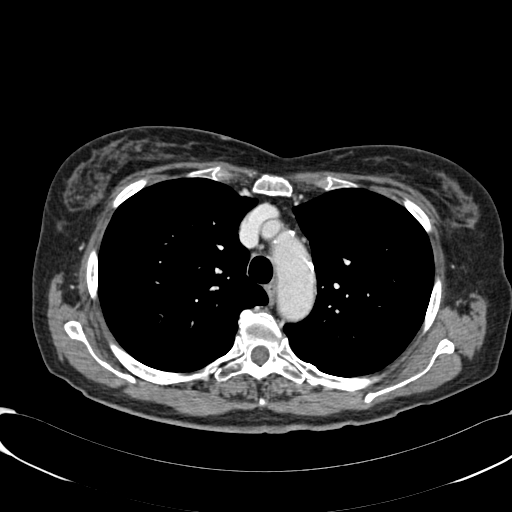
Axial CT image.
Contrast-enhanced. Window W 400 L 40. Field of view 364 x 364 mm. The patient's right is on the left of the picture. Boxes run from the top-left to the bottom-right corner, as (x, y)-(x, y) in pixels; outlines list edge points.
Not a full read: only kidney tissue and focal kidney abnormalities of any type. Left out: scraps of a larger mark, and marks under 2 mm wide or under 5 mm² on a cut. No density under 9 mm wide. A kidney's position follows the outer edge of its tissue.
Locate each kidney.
The slice lies above the level of the kidneys, by roughly 21 cm; no kidney tissue is cut.
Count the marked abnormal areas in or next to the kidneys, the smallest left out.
None.